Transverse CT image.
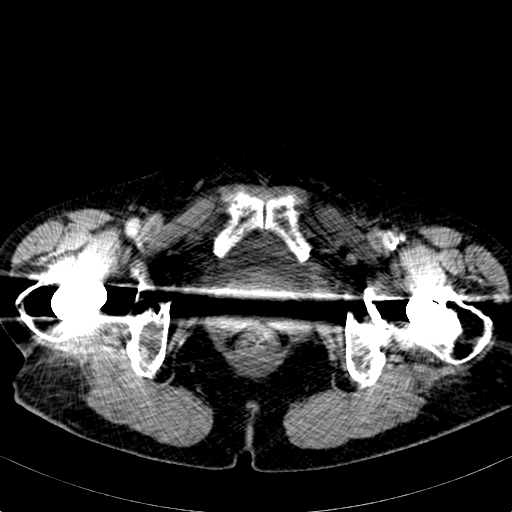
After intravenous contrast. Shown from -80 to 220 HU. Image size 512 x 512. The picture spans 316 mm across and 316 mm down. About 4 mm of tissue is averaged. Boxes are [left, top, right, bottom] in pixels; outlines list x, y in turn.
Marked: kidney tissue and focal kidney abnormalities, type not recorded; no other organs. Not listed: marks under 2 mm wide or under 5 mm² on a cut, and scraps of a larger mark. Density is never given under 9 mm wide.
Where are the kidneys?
No kidney is on this slice, which lies roughly 19 cm below the level of the kidneys.
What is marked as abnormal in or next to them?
None.